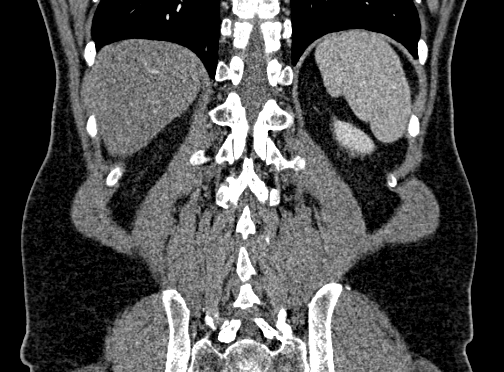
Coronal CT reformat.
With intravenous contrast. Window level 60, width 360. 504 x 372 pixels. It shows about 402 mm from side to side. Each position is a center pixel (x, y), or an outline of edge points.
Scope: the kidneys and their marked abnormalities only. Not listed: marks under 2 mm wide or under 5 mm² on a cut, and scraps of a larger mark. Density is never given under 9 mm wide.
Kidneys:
The right kidney is not seen on this cut. Left kidney tissue: outline (337, 121) (348, 122) (356, 128) (358, 128) (370, 138) (373, 145) (366, 152) (360, 153) (340, 144) (336, 137) (334, 130) (335, 123).
No focal abnormality is recorded in the left kidney on this cut.